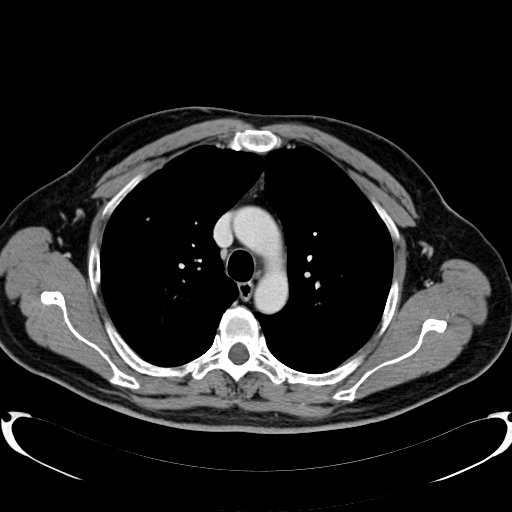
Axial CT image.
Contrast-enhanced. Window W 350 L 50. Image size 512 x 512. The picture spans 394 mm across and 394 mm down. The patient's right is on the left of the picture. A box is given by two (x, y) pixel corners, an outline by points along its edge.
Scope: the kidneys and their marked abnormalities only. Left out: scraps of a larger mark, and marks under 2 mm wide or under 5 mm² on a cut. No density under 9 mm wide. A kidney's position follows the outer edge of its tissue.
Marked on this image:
The slice lies above the level of the kidneys, by about 18 cm; no kidney tissue is cut.